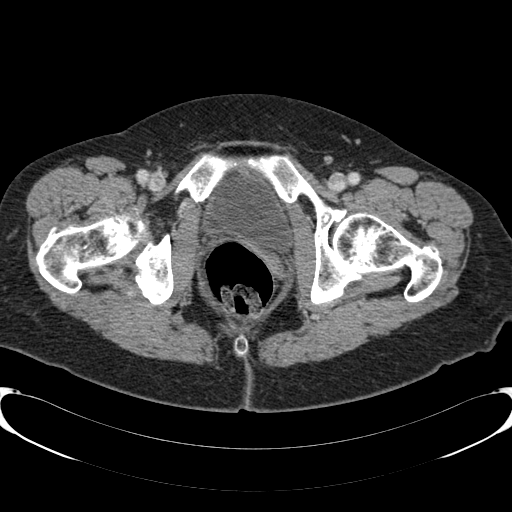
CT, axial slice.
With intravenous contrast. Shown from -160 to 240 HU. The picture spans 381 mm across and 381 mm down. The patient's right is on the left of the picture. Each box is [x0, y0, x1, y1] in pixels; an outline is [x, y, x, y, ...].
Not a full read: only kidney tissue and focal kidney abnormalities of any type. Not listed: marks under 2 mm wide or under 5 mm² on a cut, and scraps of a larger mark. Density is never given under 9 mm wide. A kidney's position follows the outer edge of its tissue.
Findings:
This slice is about 15 cm below the level of the kidneys and shows no kidney.